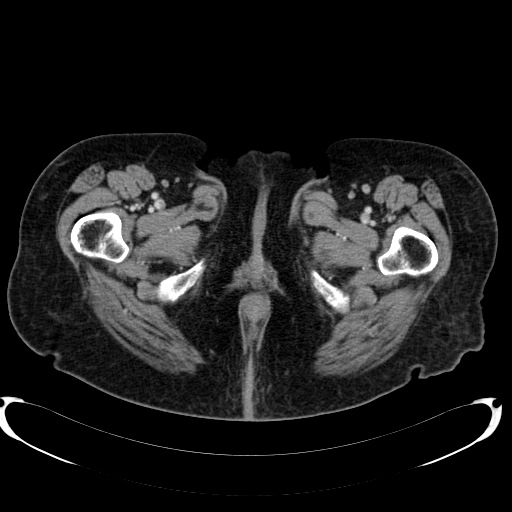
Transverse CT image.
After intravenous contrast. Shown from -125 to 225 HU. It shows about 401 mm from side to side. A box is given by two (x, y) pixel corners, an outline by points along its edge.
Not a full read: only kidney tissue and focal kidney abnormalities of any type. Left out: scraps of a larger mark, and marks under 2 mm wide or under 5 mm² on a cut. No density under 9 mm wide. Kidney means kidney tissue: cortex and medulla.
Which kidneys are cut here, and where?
No kidney is on this slice, which lies about 20 cm below the level of the kidneys.
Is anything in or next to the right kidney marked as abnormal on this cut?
No.
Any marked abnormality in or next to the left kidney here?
No.